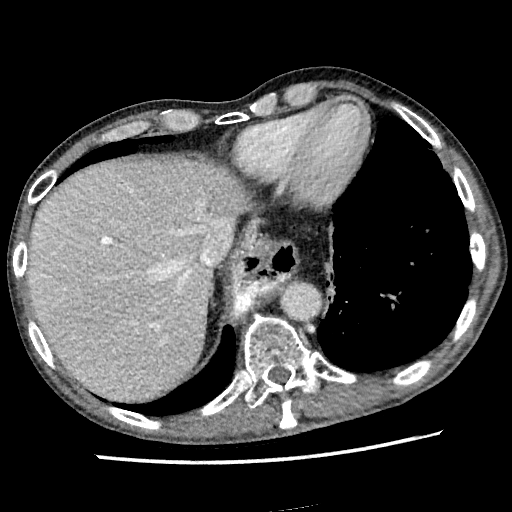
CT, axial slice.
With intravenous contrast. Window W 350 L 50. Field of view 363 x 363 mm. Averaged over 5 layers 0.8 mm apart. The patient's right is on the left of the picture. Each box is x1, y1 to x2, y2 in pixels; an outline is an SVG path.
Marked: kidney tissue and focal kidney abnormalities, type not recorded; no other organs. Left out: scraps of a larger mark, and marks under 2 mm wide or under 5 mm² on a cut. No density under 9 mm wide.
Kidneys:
This slice is less than 3 cm above the level of the kidneys and shows no kidney.